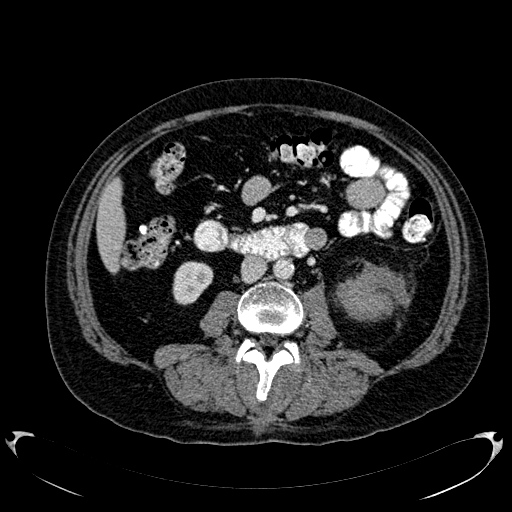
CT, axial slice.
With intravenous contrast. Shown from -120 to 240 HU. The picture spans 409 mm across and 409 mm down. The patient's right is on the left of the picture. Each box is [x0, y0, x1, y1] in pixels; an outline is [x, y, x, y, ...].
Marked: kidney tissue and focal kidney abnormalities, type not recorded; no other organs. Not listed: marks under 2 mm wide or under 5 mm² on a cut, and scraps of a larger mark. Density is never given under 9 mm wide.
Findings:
Right kidney tissue: [171, 260, 216, 307]; the slice crosses its lower third. No left kidney tissue is outlined on this cut, only the focal lesion.
- Focal lesion of the left kidney, 59 x 46 mm, outline [365, 262, 370, 262, 378, 268, 388, 269, 400, 276, 404, 280, 405, 288, 409, 292, 411, 297, 411, 303, 408, 308, 404, 307, 398, 301, 393, 301, 392, 310, 378, 317, 372, 319, 360, 319, 350, 316, 338, 298, 338, 289, 342, 285, 356, 278, 361, 273]; average density 50 HU.
No focal lesion is recorded in the right kidney on this cut.